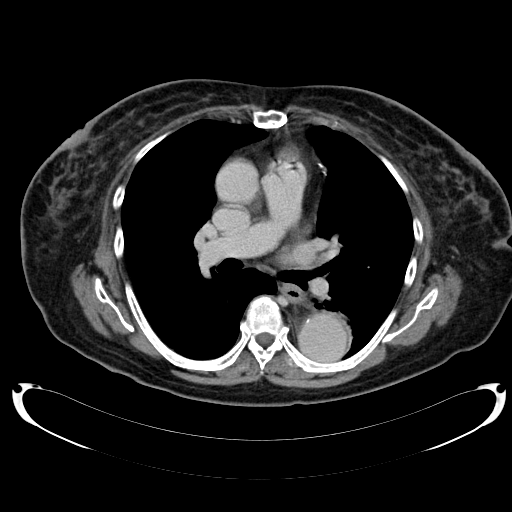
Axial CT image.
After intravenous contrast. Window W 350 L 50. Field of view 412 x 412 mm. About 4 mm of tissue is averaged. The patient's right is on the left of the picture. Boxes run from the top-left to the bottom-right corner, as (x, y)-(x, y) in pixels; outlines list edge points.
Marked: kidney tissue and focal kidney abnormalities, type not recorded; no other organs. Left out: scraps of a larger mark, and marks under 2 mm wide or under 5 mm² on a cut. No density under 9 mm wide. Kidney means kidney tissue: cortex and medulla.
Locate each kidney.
No kidney is on this slice, which lies roughly 14 cm above the level of the kidneys.
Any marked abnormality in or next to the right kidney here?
No.
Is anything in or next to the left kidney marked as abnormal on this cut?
No.